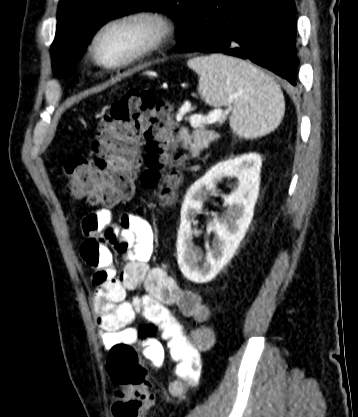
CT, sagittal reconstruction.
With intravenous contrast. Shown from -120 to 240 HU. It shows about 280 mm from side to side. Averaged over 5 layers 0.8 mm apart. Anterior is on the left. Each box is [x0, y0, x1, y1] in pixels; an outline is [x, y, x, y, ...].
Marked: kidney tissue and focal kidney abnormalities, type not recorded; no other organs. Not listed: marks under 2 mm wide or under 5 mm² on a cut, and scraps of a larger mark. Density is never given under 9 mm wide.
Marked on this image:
Left kidney tissue: outline [245, 153, 257, 153, 262, 158, 262, 168, 260, 170, 259, 182, 259, 196, 254, 208, 253, 219, 251, 221, 249, 229, 236, 254, 217, 276, 211, 281, 203, 284, 191, 282, 187, 280, 182, 274, 178, 266, 176, 256, 177, 232, 178, 227, 180, 225, 181, 206, 184, 201, 185, 195, 191, 185, 196, 180, 202, 177, 213, 165, 223, 160, 234, 158].
No lesion is recorded in the left kidney on this cut.